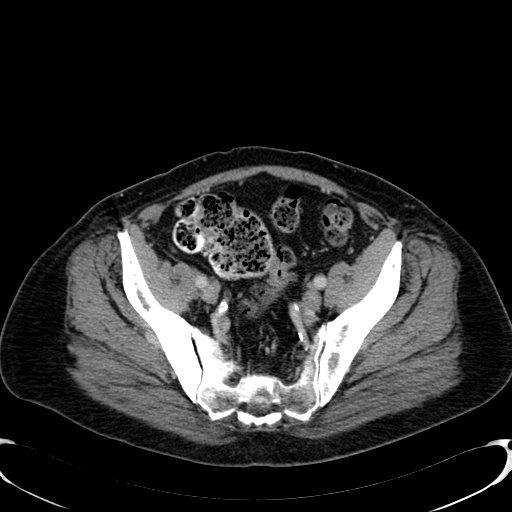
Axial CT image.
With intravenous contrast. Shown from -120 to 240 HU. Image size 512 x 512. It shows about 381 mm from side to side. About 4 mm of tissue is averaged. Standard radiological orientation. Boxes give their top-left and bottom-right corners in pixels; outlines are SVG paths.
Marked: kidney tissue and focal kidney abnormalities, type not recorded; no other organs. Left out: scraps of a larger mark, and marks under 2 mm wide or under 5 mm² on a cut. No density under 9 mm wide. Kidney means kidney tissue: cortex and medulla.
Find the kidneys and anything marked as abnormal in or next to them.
This slice is about 11 cm below the level of the kidneys and shows no kidney.